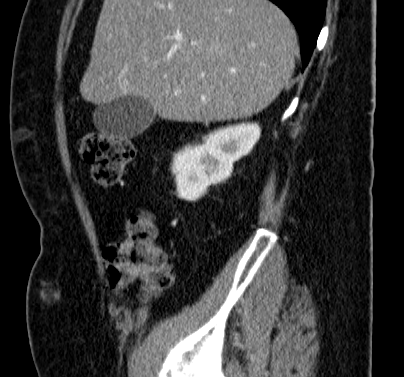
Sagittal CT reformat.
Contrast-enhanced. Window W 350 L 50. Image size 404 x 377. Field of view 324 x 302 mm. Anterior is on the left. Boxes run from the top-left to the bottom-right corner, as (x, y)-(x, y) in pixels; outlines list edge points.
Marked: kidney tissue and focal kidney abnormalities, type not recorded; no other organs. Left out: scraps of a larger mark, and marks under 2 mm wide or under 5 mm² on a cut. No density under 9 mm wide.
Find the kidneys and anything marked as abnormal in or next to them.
Right kidney tissue: (170, 122)-(263, 202).
No focal lesion is recorded in the right kidney on this cut.